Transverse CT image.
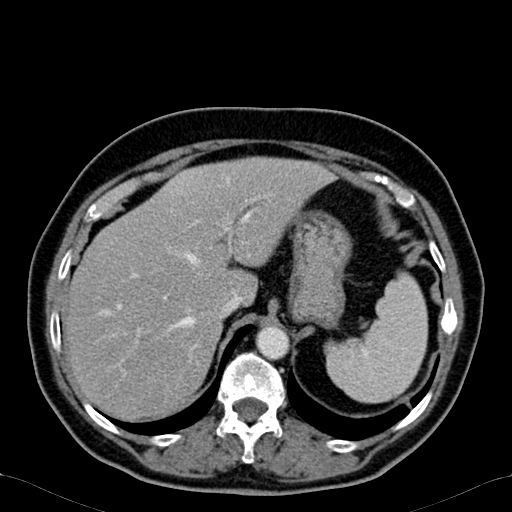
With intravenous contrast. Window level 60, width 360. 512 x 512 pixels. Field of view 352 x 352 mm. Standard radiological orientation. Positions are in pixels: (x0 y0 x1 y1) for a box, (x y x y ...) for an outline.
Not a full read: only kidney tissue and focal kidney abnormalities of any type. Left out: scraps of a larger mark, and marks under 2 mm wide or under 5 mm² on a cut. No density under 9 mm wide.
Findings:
No kidney is on this slice, which lies about 3 cm above the level of the kidney.